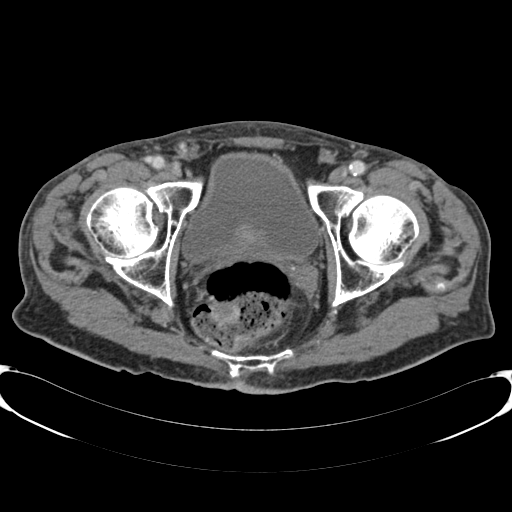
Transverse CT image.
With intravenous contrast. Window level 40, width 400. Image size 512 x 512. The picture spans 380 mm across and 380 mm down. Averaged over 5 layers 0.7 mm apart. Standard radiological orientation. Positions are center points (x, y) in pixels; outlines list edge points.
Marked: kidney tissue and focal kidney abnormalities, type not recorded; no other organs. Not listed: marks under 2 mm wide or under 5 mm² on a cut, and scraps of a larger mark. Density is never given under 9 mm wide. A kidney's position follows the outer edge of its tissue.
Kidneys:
The slice lies below the level of the kidneys, by about 19 cm; no kidney tissue is cut.